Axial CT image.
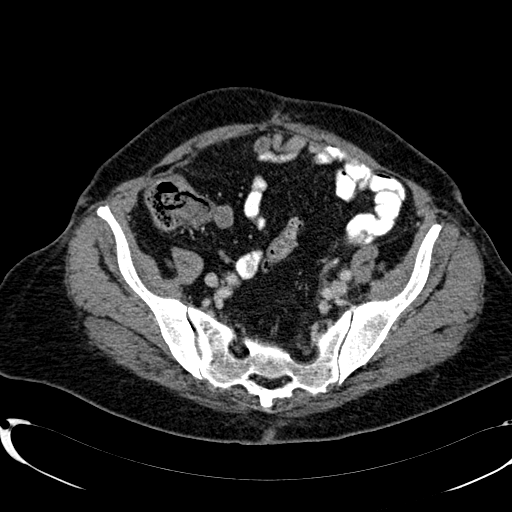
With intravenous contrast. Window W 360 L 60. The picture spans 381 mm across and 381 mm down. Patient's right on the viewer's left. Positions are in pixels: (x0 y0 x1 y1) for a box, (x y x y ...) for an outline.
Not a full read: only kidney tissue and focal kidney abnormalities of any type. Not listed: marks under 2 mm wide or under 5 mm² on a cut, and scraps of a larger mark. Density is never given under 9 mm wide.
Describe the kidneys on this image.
No kidney is on this slice, which lies about 8 cm below the level of the kidneys.